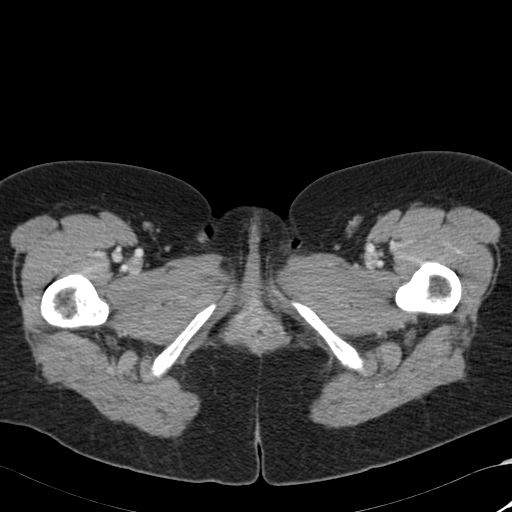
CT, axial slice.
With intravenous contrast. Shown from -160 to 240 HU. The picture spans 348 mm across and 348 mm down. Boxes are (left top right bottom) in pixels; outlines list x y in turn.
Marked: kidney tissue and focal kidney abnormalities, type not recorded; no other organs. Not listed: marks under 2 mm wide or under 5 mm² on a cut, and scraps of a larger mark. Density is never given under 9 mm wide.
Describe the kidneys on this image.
This slice is roughly 20 cm below the level of the kidneys and shows no kidney.